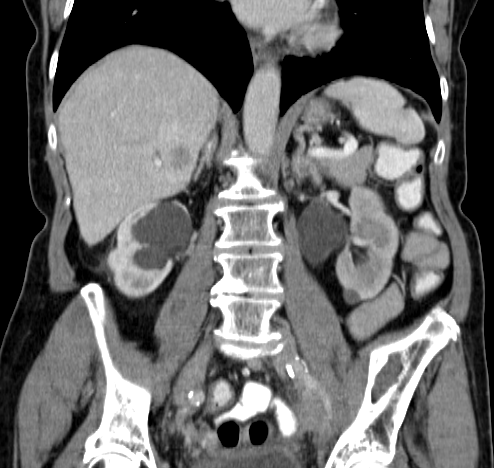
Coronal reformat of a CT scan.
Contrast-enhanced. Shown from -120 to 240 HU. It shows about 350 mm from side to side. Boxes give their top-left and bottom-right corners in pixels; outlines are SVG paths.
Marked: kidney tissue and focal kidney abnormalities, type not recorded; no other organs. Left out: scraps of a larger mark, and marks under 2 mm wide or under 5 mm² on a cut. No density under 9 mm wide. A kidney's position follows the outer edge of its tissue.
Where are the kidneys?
Right kidney x1=108 y1=201 x2=175 y2=298. Left kidney tissue: outline M363 188L373 191L382 201L385 211L396 224L398 230V246L396 254L393 259V267L391 270L390 277L383 289L372 299L367 300L365 302H360V296L356 291L344 288L342 286L336 272V263L338 257L346 249L350 251L353 260L358 264L364 259L367 253V250L361 245L360 238L357 235L353 234L351 228L352 211L349 208V201L352 192L354 190Z.
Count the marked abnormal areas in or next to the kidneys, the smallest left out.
One.
- The left kidney has a focal abnormality of 14 x 12 mm, medial lower pole, at x1=343 y1=287 x2=362 y2=306; attenuation near 20 HU, darker than the nearby kidney tissue (about 110 HU).
The right kidney shows no marked focal abnormality here.